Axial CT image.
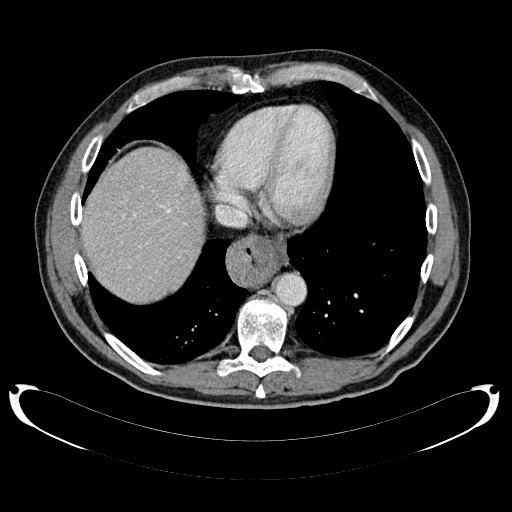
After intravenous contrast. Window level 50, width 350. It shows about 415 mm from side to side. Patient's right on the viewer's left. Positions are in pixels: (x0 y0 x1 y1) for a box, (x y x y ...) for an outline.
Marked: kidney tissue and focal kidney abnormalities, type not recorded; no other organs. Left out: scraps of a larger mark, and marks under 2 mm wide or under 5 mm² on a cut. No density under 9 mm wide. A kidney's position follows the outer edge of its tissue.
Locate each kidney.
No kidney is on this slice, which lies about 7 cm above the level of the kidneys.
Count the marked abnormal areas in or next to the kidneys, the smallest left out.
None.